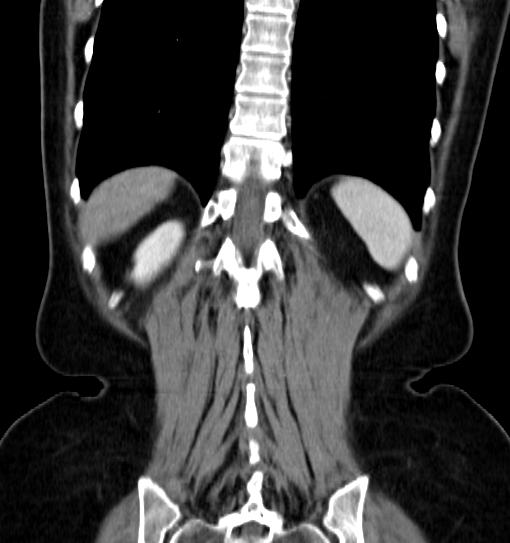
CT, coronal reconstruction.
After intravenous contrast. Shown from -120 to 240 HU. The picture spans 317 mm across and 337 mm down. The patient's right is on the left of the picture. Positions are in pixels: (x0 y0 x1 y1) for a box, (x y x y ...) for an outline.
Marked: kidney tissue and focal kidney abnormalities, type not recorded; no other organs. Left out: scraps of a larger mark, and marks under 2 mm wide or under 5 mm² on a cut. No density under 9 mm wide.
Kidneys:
Right kidney tissue: outline (168 221 178 221 182 224 184 228 182 236 182 244 176 256 166 265 164 270 153 278 146 281 135 280 131 277 135 267 136 260 134 254 137 248 145 238 151 235 151 233 154 230). No left kidney on this image.
No focal lesion is recorded in the right kidney on this cut.